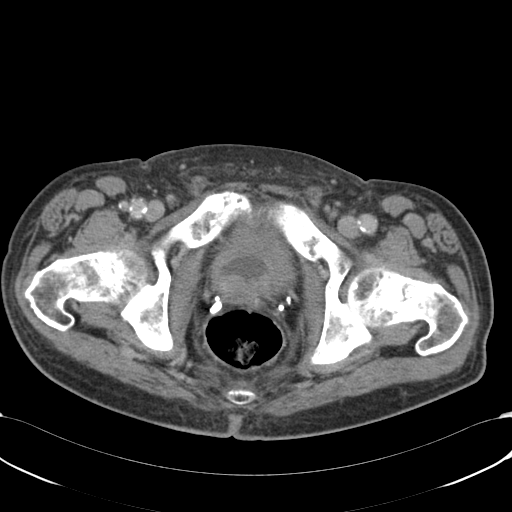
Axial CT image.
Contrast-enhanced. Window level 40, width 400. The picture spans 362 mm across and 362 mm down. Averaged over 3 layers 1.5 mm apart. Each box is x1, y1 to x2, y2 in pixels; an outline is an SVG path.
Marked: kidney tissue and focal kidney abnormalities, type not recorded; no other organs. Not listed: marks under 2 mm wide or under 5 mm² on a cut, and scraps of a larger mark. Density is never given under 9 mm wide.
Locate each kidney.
The slice lies below the level of the kidneys, by about 17 cm; no kidney tissue is cut.
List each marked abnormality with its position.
None.